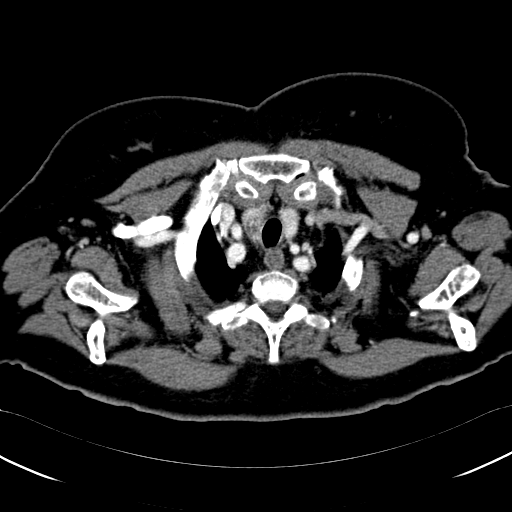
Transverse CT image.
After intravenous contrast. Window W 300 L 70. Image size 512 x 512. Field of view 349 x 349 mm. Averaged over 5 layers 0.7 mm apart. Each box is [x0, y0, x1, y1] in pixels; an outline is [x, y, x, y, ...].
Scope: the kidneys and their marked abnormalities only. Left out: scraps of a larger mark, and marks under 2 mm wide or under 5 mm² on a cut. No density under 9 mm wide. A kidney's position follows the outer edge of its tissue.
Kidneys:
The slice lies above the level of the kidneys, by roughly 20 cm; no kidney tissue is cut.